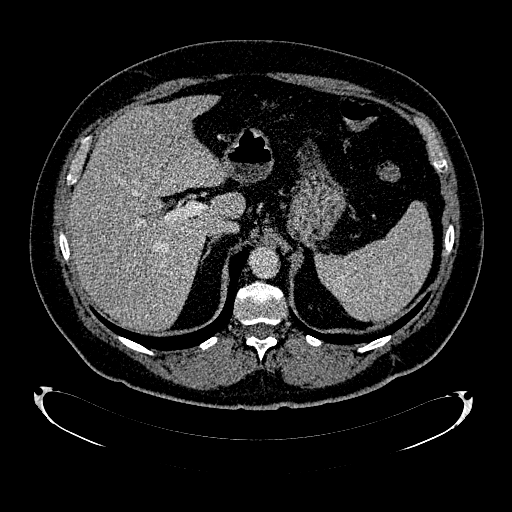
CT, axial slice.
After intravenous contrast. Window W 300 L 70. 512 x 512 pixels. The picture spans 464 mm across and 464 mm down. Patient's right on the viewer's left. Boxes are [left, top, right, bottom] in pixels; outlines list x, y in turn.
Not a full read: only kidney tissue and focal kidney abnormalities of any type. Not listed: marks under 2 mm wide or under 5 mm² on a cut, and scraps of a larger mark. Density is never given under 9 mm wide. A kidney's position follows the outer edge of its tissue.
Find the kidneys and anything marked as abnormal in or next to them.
The slice lies above the level of the kidneys, by less than 3 cm; no kidney tissue is cut.